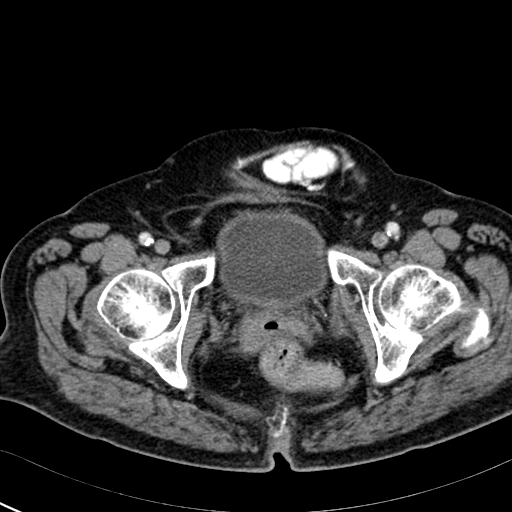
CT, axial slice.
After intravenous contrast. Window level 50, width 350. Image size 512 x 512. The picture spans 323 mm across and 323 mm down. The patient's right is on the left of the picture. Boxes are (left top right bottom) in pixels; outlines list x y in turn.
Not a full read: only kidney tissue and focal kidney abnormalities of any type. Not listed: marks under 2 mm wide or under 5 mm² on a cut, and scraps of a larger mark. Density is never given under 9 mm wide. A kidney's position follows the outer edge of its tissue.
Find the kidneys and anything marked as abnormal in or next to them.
This slice is about 16 cm below the level of the kidneys and shows no kidney.